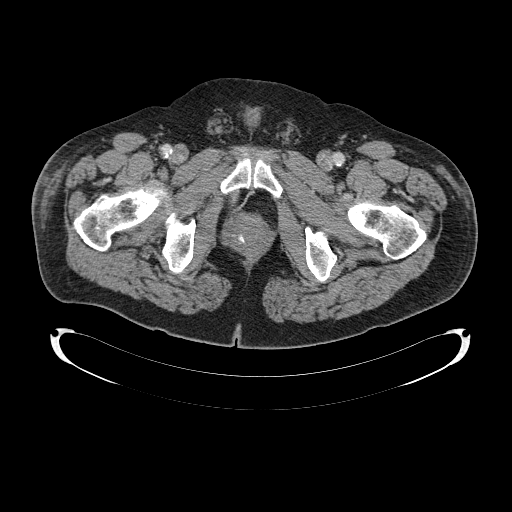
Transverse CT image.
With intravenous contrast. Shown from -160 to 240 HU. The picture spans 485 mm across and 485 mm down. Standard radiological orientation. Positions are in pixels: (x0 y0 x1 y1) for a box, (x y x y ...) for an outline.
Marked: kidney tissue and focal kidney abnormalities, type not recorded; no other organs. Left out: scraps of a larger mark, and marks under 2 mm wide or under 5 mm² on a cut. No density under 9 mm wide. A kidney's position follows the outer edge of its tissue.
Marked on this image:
The slice lies below the level of the kidneys, by roughly 18 cm; no kidney tissue is cut.